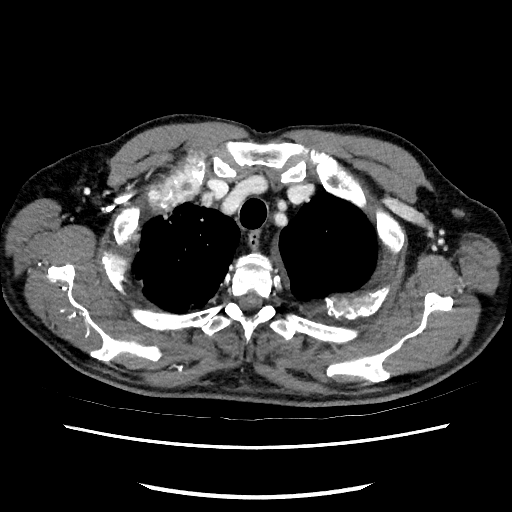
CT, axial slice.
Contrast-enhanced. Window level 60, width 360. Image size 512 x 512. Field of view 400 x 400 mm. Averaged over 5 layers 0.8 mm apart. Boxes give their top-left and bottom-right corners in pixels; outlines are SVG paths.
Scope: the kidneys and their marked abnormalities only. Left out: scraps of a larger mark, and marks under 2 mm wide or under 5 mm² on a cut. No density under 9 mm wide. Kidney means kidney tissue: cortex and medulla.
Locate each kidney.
The slice lies above the level of the kidneys, by about 21 cm; no kidney tissue is cut.
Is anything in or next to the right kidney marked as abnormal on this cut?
No.
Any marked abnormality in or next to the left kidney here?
No.